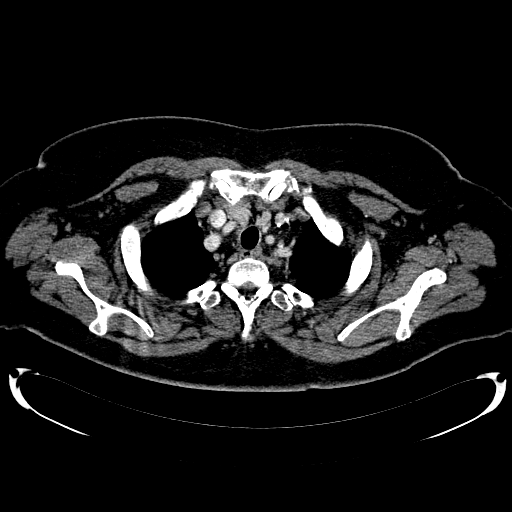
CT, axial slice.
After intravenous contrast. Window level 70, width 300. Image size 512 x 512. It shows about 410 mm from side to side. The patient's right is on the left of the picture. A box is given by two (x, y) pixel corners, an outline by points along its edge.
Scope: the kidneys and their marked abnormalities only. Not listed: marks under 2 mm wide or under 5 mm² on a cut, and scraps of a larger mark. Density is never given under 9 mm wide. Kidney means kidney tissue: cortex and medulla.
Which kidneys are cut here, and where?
No kidney is on this slice, which lies roughly 30 cm above the level of the kidney.
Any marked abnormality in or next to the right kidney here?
No.
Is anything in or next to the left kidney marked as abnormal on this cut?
No.